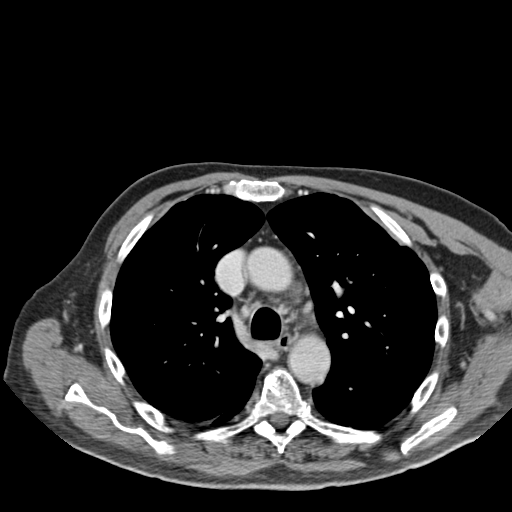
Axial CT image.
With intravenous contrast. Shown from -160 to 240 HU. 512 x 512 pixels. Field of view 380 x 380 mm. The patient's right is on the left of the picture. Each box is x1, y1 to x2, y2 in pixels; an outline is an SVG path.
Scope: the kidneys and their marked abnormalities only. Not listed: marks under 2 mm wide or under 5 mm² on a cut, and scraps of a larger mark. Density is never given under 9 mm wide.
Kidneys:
The slice lies above the level of the kidney, by about 18 cm; no kidney tissue is cut.